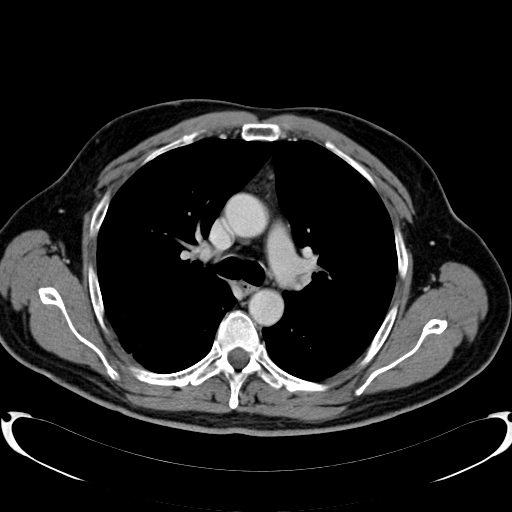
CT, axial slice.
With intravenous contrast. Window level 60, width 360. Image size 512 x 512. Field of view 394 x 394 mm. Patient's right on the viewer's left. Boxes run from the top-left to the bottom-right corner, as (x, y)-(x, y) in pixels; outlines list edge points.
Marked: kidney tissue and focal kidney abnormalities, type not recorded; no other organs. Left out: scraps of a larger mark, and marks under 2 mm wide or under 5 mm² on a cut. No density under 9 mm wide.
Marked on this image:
The slice lies above the level of the kidneys, by roughly 17 cm; no kidney tissue is cut.